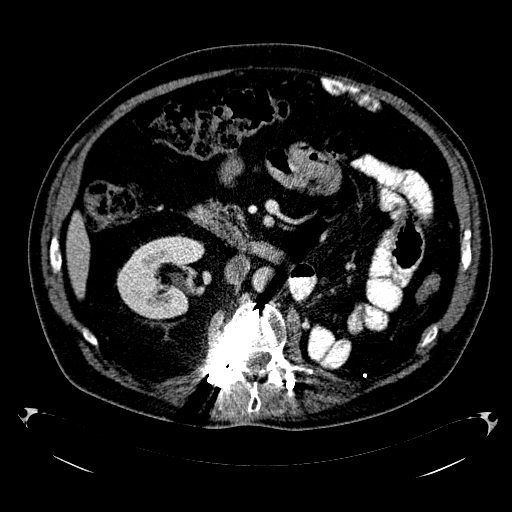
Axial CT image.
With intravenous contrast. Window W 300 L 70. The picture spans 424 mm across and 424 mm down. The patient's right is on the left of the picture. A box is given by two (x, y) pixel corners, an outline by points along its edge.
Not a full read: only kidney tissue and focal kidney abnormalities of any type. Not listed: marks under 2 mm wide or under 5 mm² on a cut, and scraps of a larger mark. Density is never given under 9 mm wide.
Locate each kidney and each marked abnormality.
The right renal parenchyma is at (115, 235)-(205, 320), at the level of its interpolar region. The left kidney is absent.
The right kidney shows no marked abnormality here.